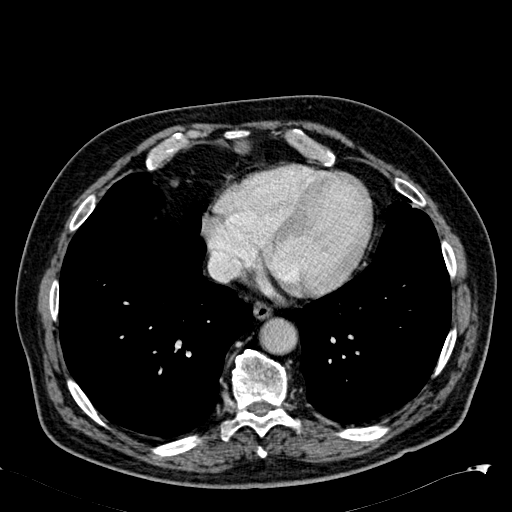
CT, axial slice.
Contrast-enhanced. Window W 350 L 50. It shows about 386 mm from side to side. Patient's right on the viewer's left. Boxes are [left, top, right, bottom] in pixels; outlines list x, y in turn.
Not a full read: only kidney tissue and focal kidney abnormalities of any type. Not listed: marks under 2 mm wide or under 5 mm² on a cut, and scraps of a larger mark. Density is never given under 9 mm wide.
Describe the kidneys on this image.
The slice lies above the level of the kidney, by about 10 cm; no kidney tissue is cut.